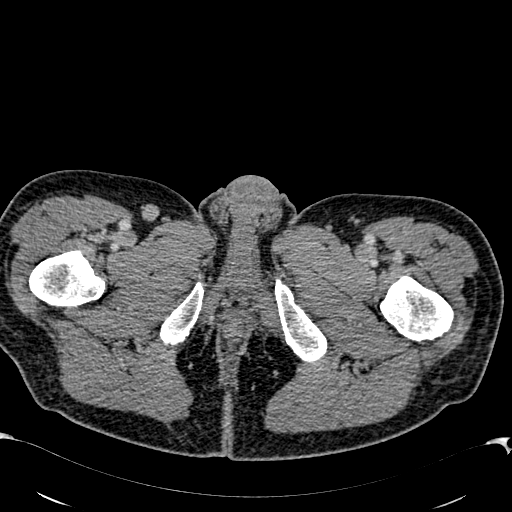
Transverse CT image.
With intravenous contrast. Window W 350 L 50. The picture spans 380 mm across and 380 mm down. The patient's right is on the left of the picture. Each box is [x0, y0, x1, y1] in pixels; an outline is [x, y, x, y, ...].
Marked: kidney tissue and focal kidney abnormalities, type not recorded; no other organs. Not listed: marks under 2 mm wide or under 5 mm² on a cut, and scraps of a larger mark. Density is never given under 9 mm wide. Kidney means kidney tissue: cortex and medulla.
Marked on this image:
The slice lies below the level of the kidneys, by roughly 17 cm; no kidney tissue is cut.